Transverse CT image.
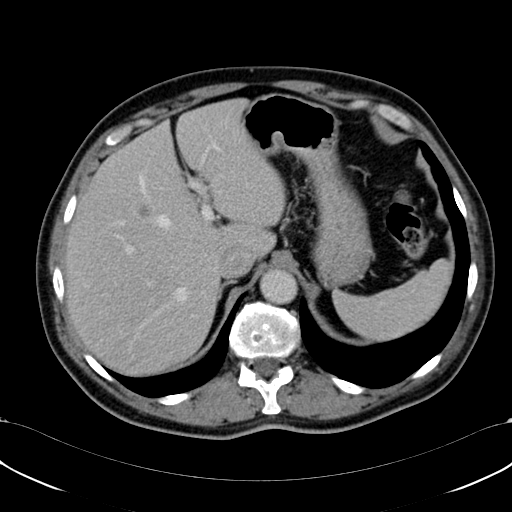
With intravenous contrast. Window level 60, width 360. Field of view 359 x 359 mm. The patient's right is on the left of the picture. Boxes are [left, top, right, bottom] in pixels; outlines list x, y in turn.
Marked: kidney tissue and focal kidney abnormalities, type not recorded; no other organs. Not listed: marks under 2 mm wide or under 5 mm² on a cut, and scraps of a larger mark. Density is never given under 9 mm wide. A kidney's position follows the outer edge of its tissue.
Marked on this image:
This slice is roughly 3 cm above the level of the kidneys and shows no kidney.